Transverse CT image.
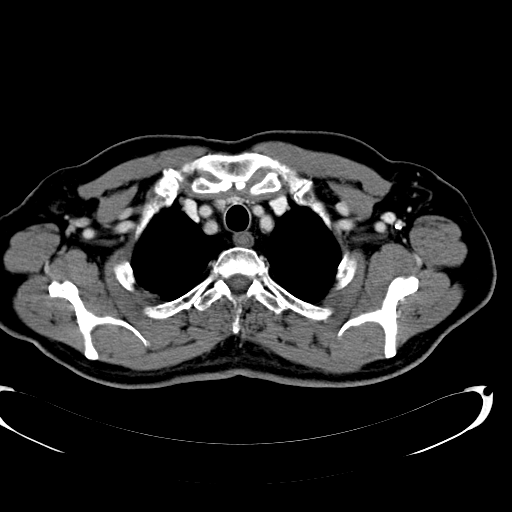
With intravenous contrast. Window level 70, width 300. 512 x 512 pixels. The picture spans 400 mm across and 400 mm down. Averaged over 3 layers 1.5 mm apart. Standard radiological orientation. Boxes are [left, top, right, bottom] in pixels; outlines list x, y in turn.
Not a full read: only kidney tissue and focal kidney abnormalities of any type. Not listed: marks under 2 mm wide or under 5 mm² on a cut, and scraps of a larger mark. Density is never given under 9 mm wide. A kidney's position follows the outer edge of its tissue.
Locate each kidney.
This slice is roughly 27 cm above the level of the kidney and shows no kidney.
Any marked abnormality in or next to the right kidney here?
No.
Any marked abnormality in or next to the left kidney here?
No.